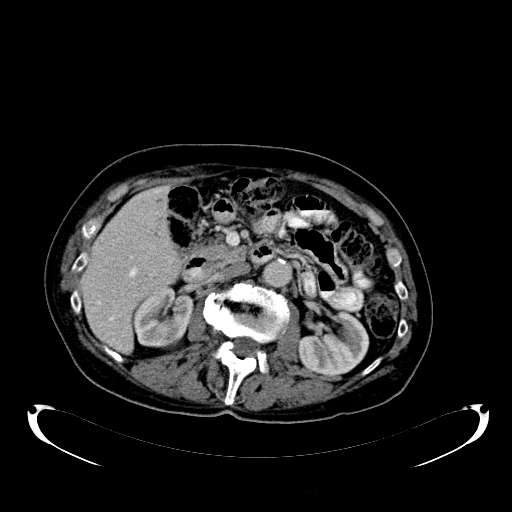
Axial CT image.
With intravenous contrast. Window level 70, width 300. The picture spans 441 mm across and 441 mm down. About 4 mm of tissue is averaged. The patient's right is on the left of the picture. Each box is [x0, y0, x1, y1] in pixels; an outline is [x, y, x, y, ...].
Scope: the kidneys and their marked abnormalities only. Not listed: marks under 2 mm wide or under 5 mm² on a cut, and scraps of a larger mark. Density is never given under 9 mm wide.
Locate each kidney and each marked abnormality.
Right kidney tissue: outline [161, 288, 170, 288, 175, 292, 175, 302, 173, 299, 169, 307, 160, 315, 161, 320, 163, 322, 168, 321, 173, 317, 176, 312, 175, 303, 180, 296, 188, 296, 191, 298, 191, 317, 188, 323, 185, 336, 180, 343, 177, 341, 168, 346, 168, 348, 144, 346, 140, 343, 136, 333, 135, 315, 141, 304, 151, 294]. Left kidney tissue: outline [339, 312, 349, 313, 350, 315, 358, 319, 365, 327, 369, 338, 368, 351, 365, 358, 351, 372, 339, 376, 330, 376, 312, 372, 311, 370, 305, 368, 302, 365, 300, 353, 298, 352, 298, 346, 300, 345, 301, 339, 304, 337, 313, 336, 321, 338, 325, 334, 334, 334, 339, 339, 343, 339, 344, 331, 342, 330, 342, 326, 334, 320, 334, 316, 336, 316], cut through its middle third.